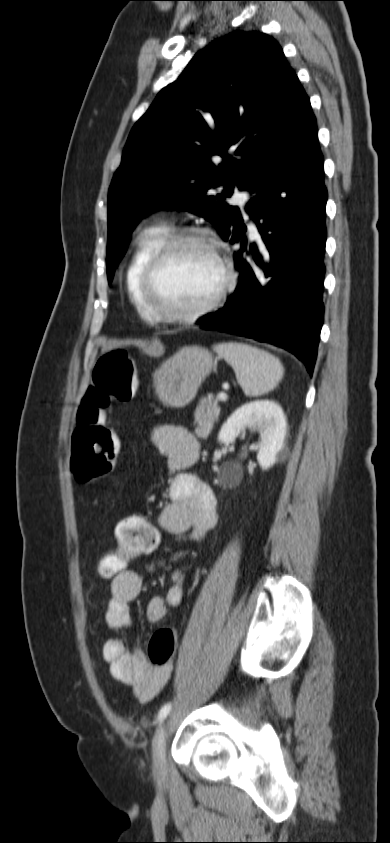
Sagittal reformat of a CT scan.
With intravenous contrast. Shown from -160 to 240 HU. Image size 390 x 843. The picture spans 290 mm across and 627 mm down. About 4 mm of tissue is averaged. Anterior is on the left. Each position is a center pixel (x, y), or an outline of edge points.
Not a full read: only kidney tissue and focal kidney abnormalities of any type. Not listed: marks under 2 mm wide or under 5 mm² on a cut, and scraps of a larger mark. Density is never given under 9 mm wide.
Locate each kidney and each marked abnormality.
Left kidney tissue: outline (262, 399) (275, 401) (281, 407) (285, 414) (288, 428) (289, 447) (282, 448) (277, 453) (276, 462) (268, 469) (268, 471) (261, 467) (259, 462) (258, 451) (260, 448) (260, 434) (256, 430) (247, 430) (231, 443) (225, 443) (219, 439) (219, 433) (222, 426) (238, 408) (242, 405) (247, 405) (252, 401).
- Abnormality of the left kidney, posterior part, 14 x 10 mm, at center (283, 456); average density 25 HU, hypodense to the adjacent parenchyma (165 HU).